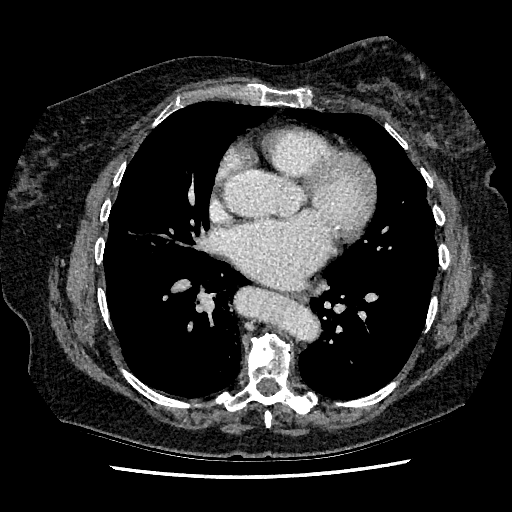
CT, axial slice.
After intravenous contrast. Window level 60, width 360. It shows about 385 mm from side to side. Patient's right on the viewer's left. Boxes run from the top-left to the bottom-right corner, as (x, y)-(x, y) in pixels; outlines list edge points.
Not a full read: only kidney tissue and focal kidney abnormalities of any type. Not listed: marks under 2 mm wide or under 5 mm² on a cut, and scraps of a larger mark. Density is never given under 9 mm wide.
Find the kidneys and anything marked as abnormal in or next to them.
The slice lies above the level of the kidneys, by about 6 cm; no kidney tissue is cut.